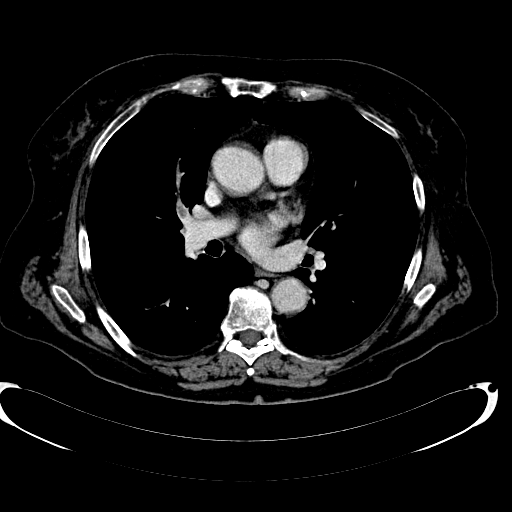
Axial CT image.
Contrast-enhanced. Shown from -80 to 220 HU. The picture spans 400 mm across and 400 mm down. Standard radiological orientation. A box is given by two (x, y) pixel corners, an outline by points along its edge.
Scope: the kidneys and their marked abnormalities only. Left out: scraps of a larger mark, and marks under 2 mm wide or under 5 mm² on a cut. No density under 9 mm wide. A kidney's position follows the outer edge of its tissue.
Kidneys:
This slice is roughly 15 cm above the level of the kidneys and shows no kidney.